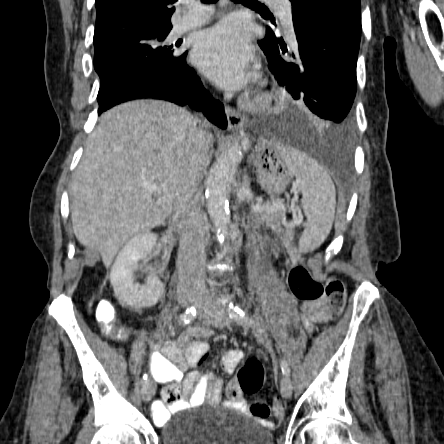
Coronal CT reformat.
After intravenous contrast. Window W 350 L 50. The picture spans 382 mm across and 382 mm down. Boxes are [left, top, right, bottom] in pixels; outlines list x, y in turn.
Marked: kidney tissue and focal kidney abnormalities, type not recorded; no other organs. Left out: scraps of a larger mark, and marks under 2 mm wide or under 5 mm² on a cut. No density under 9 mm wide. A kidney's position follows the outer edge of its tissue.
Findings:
Right kidney [107, 231, 166, 314]. No left kidney on this image.
No focal abnormality is marked in the right kidney on this image.